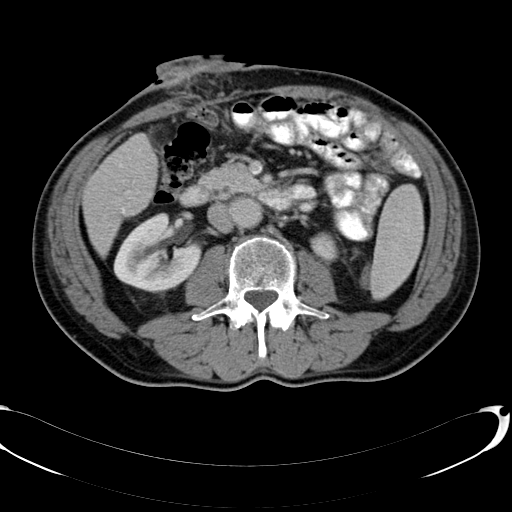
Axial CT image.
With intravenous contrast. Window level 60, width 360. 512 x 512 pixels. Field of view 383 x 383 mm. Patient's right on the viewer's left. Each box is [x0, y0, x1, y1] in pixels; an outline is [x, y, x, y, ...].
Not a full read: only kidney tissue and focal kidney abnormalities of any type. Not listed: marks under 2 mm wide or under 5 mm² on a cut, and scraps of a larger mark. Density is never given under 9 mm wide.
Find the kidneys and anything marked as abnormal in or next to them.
Right kidney tissue: outline [159, 214, 167, 215, 167, 230, 170, 235, 159, 243, 158, 249, 164, 251, 164, 254, 167, 257, 167, 261, 169, 262, 174, 257, 176, 250, 182, 249, 183, 247, 190, 245, 191, 243, 199, 242, 201, 243, 201, 257, 199, 258, 197, 266, 195, 267, 193, 273, 189, 275, 183, 282, 168, 290, 150, 291, 142, 290, 139, 287, 127, 285, 125, 282, 120, 281, 116, 277, 114, 272, 115, 259, 116, 255, 119, 252, 120, 246, 123, 244, 128, 235, 136, 227, 141, 225, 148, 219, 153, 218]; the slice crosses its interpolar region. Left kidney tissue: outline [319, 234, 329, 235, 333, 239, 334, 244, 336, 245, 337, 257, 333, 259, 332, 261, 328, 261, 327, 259, 319, 257, 317, 254, 315, 254, 313, 248, 311, 247, 311, 239, 316, 237], cut through its upper pole.
No focal lesion is recorded in either kidney on this cut.